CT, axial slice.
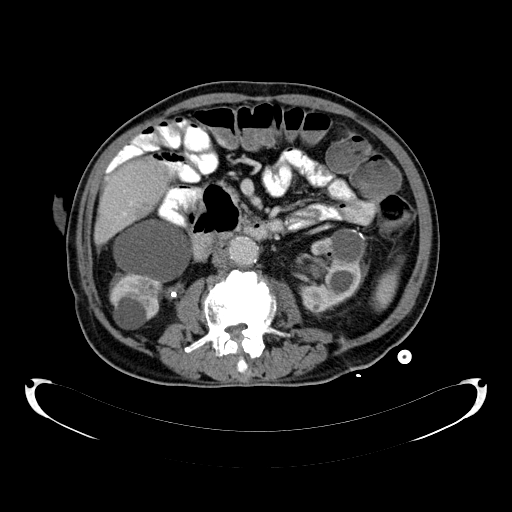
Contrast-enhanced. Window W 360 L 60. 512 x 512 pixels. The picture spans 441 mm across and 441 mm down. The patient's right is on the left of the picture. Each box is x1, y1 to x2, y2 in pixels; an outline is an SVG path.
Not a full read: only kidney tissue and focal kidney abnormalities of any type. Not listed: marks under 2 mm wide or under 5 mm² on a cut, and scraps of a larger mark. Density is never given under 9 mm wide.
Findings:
Right kidney tissue: outline M124 272L131 274H141L162 282L160 286L159 293V307L155 315L150 319L146 320V311L143 306L131 298H122L116 307L112 305L111 300L110 302V293H112V288L120 279L123 278Z. Left kidney tissue: outline M327 239H330L329 246L342 265L346 263H352L361 257L360 289L357 293L355 292L347 300L333 308L319 311L320 306L318 304H316L313 307V311H310L304 306V302L299 286L312 287L325 286L327 284V275L330 269L329 267L331 266L330 259L324 254L314 255L312 253V247L314 244Z, at the level of its interpolar region.
| Finding | Site and notes | Size | Density | Location |
|---|---|---|---|---|
| lesion, right kidney | - | 18 mm | - | x1=108 y1=270 x2=124 y2=291 |
| lesion, right kidney | - | 69 mm | attenuation near 20 HU, near water density | outline M150 218L165 220L178 227L189 238L192 246L191 259L188 262L186 268L179 277L170 281L161 282L140 274L126 273L121 270L113 261L112 249L117 237L125 230Z |
| lesion, right kidney | posterior part | 30 mm | about 10 HU inside, near water density | outline M123 297H129L138 301L145 308L146 320L142 327L138 329H125L117 325L115 322L113 317L114 309L118 304L119 300Z |
| lesion, right kidney | smaller than 5 mm in this plane | - | - | x1=148 y1=284 x2=155 y2=290 |
| lesion, left kidney | posteromedial part | 7 mm | - | x1=312 y1=303 x2=321 y2=312 |
| lesion, left kidney | anterior part | 32 mm | about 20 HU inside, close to water in density | outline M340 229H351L358 232L365 241L364 249L360 257L353 263H347L344 265H341L339 260L334 255L332 250L329 247L332 234L335 231Z |
| lesion, left kidney | - | 23 mm | attenuation near 10 HU, close to water in density | outline M337 270L342 271L346 270L353 275V281L351 286L342 294L337 295L330 290L331 276Z |